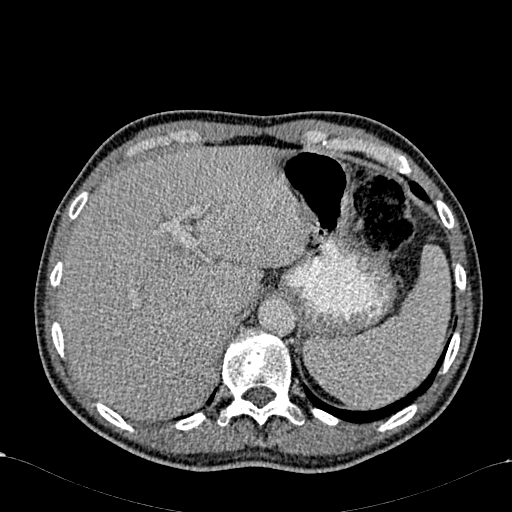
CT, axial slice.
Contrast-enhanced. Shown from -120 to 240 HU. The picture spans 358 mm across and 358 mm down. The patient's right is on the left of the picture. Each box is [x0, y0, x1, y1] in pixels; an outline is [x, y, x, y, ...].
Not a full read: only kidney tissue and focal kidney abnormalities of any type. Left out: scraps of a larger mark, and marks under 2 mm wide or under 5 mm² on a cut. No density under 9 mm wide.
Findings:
This slice is less than 3 cm above the level of the kidney and shows no kidney.